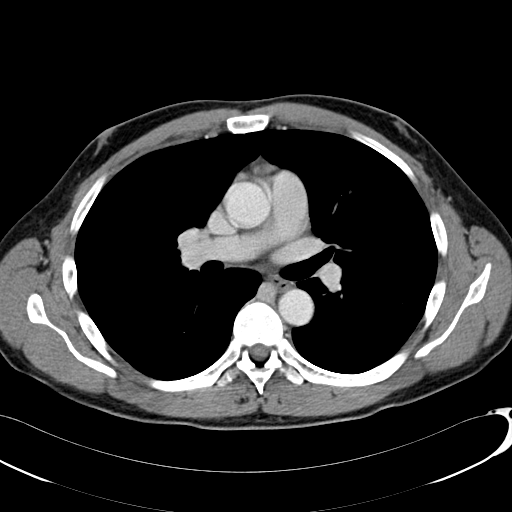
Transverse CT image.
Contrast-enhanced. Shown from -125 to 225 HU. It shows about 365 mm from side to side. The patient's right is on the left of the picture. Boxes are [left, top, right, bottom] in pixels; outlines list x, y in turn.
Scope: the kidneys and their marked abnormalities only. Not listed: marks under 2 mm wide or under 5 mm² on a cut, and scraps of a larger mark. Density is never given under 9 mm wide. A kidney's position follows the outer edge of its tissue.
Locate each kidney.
No kidney is on this slice, which lies roughly 16 cm above the level of the kidneys.
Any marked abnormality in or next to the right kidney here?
No.
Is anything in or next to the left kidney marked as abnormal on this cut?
No.